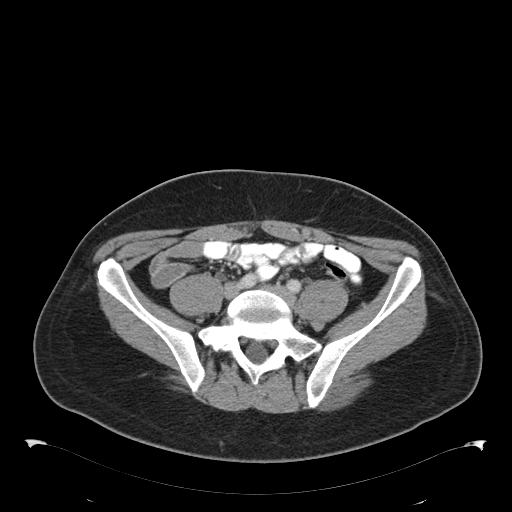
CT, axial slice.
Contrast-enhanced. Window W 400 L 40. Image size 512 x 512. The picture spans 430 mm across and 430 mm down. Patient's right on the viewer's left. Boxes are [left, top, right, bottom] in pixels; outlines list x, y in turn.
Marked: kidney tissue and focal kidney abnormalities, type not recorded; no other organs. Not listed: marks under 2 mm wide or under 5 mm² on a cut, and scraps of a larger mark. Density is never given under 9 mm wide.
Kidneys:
This slice is about 9 cm below the level of the kidneys and shows no kidney.